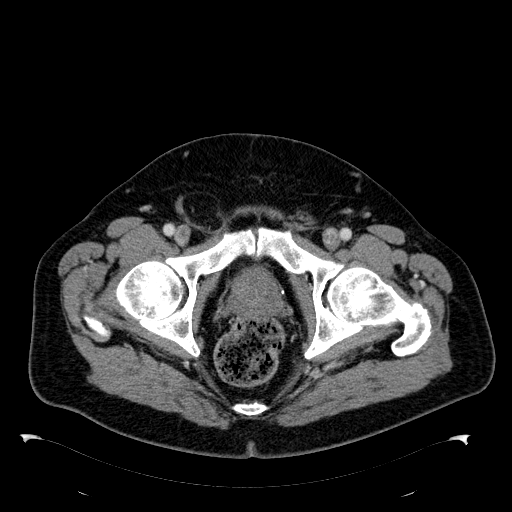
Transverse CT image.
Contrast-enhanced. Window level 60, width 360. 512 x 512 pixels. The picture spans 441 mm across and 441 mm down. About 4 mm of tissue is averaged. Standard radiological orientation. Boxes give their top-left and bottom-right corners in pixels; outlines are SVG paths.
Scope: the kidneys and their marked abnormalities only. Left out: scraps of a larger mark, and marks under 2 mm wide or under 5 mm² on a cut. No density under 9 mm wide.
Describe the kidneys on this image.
No kidney is on this slice, which lies about 19 cm below the level of the kidneys.